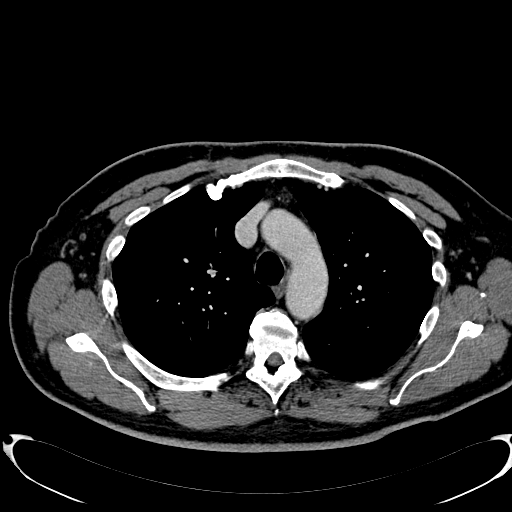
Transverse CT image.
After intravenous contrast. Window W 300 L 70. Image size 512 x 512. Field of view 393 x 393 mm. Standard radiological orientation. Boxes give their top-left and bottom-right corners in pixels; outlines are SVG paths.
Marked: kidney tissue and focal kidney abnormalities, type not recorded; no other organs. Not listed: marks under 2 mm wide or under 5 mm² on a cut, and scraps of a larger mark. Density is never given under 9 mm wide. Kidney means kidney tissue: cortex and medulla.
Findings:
This slice is roughly 22 cm above the level of the kidneys and shows no kidney.